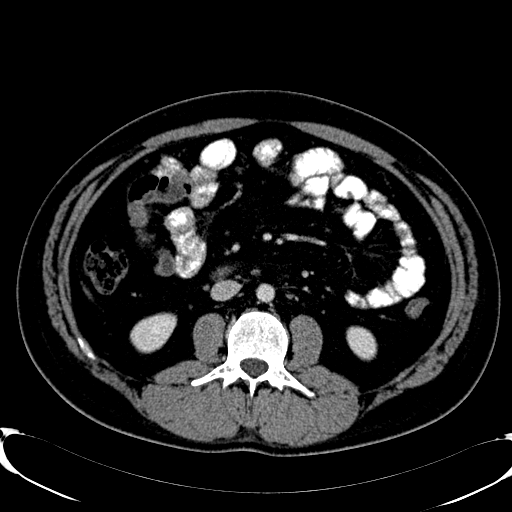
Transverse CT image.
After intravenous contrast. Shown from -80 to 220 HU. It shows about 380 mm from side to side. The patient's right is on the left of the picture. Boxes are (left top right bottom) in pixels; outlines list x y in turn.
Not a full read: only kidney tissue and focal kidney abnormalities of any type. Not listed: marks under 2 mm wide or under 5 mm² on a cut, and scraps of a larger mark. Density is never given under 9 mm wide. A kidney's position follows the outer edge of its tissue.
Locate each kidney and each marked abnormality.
Right kidney (130 312 179 354), at the level of its lower pole. Left kidney (345 325 380 362), cut through its lower pole.
No focal abnormality is marked in either kidney on this image.